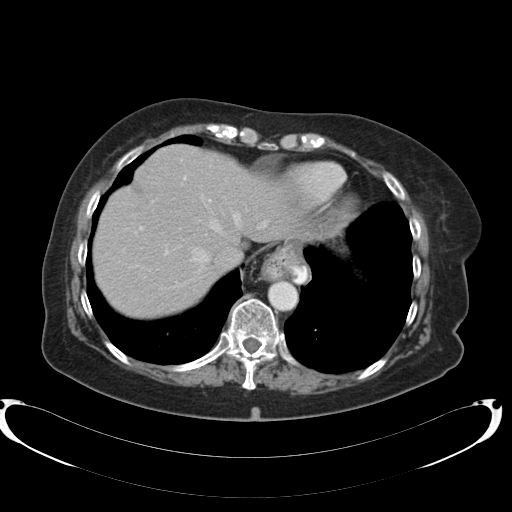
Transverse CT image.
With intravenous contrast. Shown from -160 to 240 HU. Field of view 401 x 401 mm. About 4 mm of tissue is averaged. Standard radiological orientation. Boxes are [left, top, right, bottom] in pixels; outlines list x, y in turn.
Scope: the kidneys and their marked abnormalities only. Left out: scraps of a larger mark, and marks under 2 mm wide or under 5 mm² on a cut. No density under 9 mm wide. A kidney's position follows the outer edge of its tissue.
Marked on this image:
The slice lies above the level of the kidneys, by roughly 4 cm; no kidney tissue is cut.